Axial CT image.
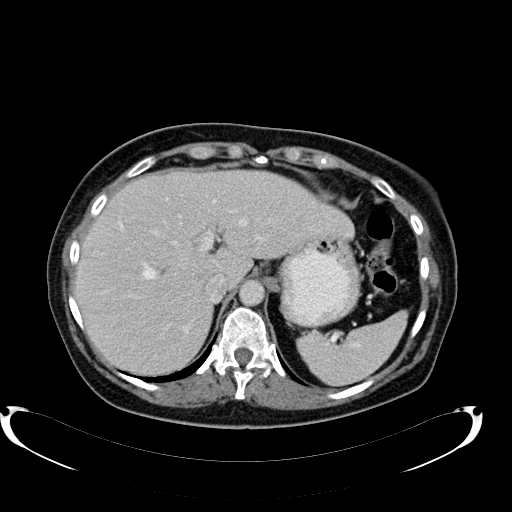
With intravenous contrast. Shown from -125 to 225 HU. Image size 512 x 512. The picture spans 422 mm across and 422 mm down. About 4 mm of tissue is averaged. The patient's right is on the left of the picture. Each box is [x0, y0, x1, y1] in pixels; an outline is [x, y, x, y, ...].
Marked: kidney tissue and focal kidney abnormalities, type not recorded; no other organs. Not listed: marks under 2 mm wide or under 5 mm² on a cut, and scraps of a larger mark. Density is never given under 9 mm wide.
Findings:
No kidney is on this slice, which lies less than 3 cm above the level of the kidneys.